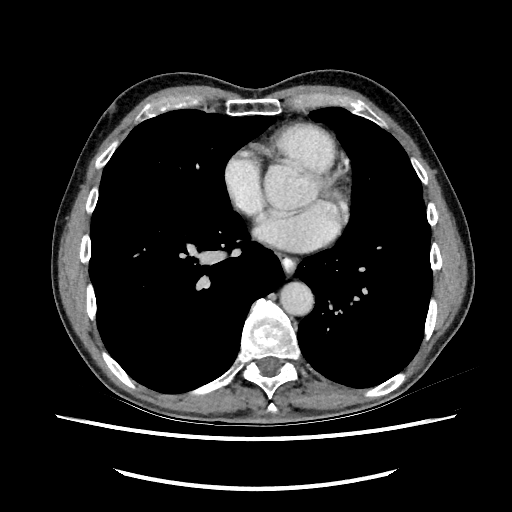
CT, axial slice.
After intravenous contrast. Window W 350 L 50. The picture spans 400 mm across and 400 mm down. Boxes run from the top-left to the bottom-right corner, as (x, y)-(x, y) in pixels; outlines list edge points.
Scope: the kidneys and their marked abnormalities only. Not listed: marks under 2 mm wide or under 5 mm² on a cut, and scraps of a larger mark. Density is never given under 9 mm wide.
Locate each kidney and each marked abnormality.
This slice is about 9 cm above the level of the kidneys and shows no kidney.